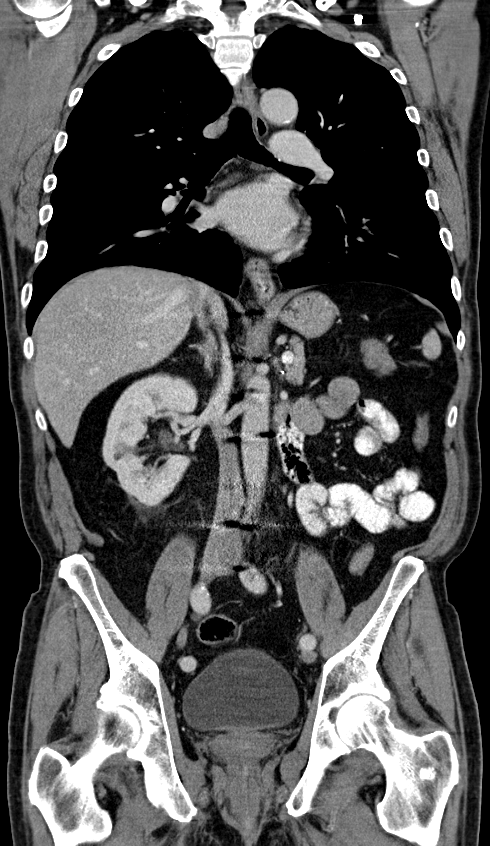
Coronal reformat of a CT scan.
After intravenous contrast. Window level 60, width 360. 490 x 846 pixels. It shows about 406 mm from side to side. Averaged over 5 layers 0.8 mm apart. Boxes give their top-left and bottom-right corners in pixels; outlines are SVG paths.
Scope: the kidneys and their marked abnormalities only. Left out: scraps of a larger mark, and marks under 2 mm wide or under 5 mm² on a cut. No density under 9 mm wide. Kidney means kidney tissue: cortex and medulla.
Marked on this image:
Right kidney tissue: x1=101 y1=373 x2=198 y2=507. The left kidney is absent.
| Finding | Site and notes | Size | Density | Location |
|---|---|---|---|---|
| lesion, right kidney | lateral part | 10 x 6 mm | - | x1=113 y1=450 x2=126 y2=461 |